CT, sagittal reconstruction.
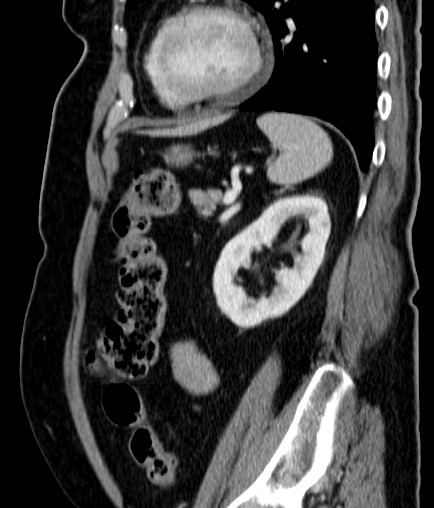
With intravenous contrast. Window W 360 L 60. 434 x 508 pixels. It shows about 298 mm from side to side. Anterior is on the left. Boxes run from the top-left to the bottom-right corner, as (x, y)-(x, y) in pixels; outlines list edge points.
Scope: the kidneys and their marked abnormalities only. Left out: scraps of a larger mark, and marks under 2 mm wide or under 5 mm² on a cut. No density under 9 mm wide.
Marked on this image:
Left kidney tissue: outline (302, 196) (316, 197) (325, 201) (329, 210) (331, 231) (325, 248) (323, 260) (314, 279) (304, 294) (292, 307) (279, 316) (271, 316) (249, 329) (242, 329) (226, 316) (217, 303) (213, 288) (213, 276) (215, 265) (220, 255) (220, 252) (235, 235) (254, 222) (263, 211) (274, 201) (280, 201) (283, 199).